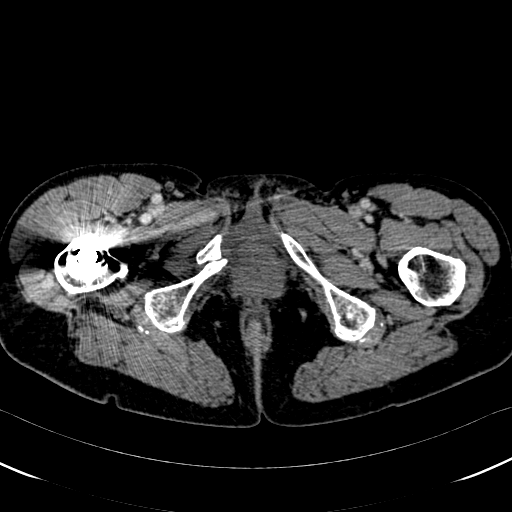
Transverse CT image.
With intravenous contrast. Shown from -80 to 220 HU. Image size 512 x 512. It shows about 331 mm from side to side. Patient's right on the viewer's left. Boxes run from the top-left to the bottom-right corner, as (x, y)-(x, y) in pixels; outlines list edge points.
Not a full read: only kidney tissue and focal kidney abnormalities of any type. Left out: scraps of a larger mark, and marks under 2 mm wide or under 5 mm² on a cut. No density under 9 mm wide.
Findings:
No kidney is on this slice, which lies about 15 cm below the level of the kidneys.